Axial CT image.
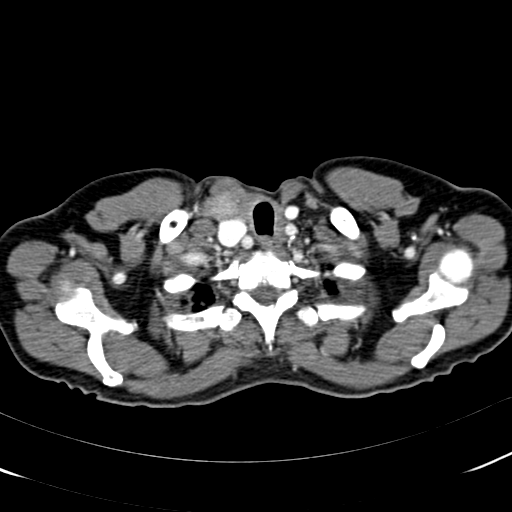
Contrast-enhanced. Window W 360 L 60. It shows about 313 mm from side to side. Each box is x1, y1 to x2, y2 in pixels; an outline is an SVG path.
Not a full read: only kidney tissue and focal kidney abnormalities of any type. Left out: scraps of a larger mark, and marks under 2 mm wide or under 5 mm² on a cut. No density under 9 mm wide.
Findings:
No kidney is on this slice, which lies about 23 cm above the level of the kidneys.